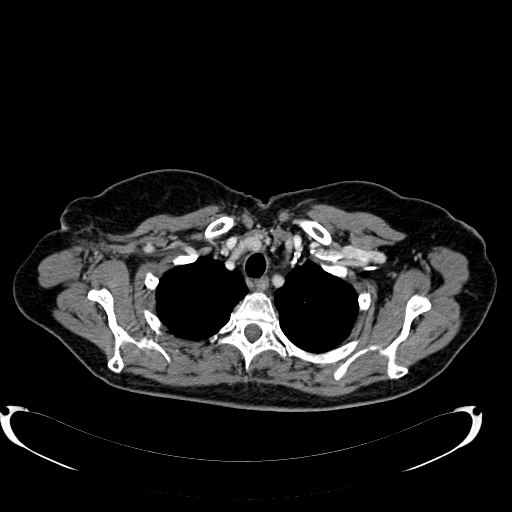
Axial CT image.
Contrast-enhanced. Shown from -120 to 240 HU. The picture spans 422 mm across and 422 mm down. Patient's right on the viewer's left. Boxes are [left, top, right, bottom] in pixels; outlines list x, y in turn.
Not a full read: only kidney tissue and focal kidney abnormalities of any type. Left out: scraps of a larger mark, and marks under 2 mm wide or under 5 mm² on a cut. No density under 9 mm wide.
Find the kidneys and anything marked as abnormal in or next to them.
No kidney is on this slice, which lies about 20 cm above the level of the kidneys.